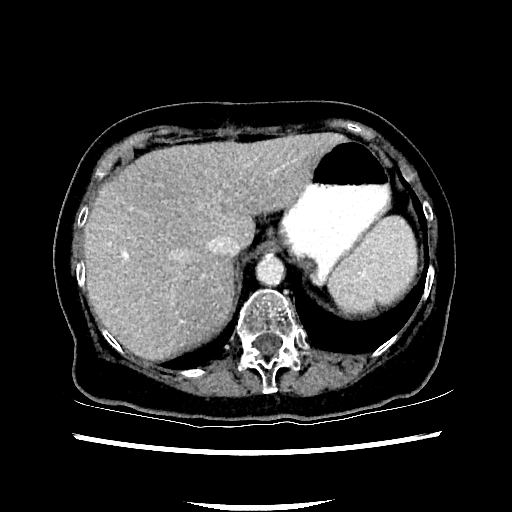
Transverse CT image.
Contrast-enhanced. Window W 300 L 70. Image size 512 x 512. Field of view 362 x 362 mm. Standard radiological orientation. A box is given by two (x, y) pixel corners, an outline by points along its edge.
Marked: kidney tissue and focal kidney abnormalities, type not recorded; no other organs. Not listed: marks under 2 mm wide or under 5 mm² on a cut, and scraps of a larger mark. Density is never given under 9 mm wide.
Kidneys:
The slice lies above the level of the kidneys, by about 3 cm; no kidney tissue is cut.